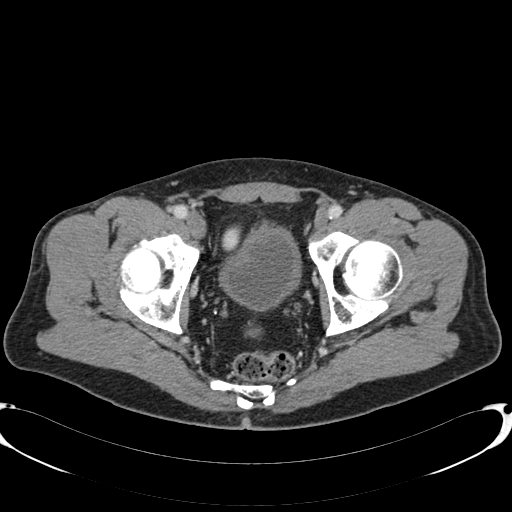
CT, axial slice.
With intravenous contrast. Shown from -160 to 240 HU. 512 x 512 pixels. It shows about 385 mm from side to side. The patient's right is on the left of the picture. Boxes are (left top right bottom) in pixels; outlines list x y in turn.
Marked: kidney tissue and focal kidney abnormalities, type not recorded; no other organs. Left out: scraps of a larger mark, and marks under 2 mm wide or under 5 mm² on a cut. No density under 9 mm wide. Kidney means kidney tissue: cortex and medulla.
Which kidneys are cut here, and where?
No kidney is on this slice, which lies about 15 cm below the level of the kidneys.
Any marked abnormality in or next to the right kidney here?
No.
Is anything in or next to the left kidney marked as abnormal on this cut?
No.